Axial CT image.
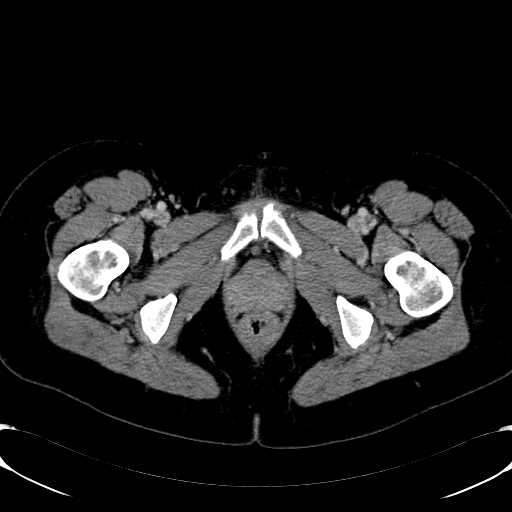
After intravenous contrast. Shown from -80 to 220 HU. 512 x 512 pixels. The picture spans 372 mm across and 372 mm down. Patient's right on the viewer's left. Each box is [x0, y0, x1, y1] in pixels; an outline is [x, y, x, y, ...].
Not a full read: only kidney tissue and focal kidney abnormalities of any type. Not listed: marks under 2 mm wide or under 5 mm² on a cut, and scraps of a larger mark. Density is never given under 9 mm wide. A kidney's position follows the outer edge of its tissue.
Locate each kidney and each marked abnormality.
The slice lies below the level of the kidneys, by about 18 cm; no kidney tissue is cut.